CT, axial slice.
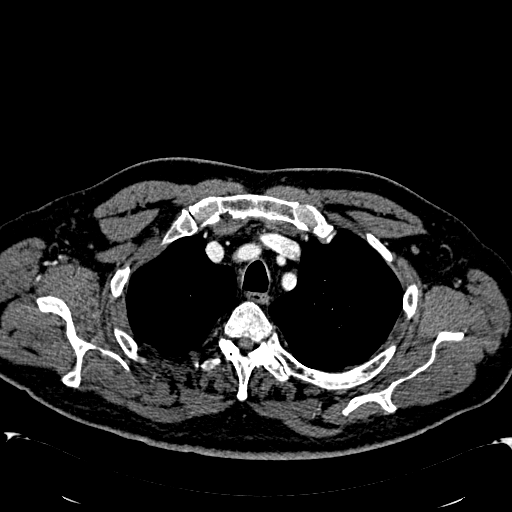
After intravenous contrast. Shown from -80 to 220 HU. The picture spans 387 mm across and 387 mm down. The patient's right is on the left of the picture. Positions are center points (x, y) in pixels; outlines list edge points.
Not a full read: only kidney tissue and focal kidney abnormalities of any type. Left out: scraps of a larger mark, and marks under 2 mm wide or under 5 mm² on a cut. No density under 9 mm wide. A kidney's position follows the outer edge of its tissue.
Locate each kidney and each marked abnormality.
No kidney is on this slice, which lies about 22 cm above the level of the kidneys.